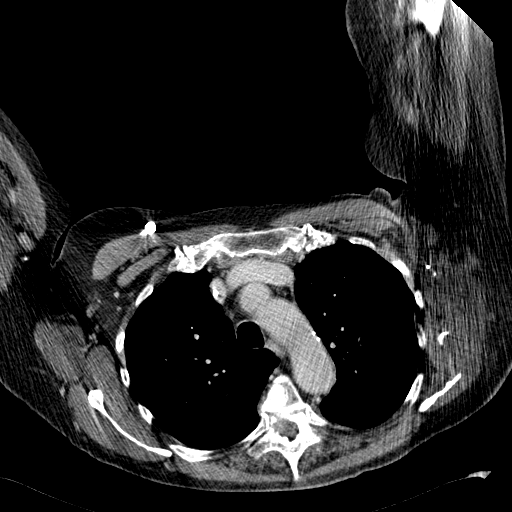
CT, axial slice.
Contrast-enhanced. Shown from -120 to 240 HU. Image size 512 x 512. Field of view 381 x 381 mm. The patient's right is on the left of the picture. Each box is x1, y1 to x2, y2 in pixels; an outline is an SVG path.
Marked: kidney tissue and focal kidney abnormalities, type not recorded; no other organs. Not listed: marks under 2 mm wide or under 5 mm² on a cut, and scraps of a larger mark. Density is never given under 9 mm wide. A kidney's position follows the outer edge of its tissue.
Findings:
No kidney is on this slice, which lies roughly 15 cm above the level of the kidneys.